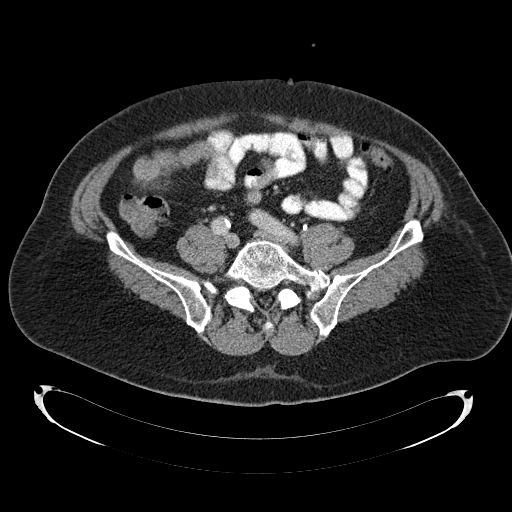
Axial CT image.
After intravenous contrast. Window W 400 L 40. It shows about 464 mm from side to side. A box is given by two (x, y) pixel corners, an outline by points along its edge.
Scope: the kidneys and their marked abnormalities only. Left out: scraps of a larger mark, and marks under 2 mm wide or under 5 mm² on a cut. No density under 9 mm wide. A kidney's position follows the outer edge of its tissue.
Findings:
The slice lies below the level of the kidneys, by roughly 6 cm; no kidney tissue is cut.